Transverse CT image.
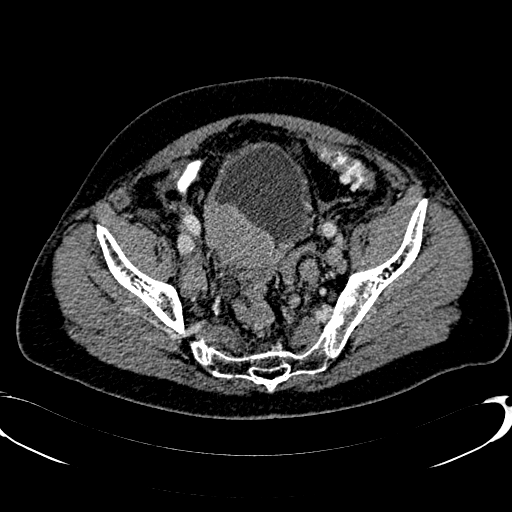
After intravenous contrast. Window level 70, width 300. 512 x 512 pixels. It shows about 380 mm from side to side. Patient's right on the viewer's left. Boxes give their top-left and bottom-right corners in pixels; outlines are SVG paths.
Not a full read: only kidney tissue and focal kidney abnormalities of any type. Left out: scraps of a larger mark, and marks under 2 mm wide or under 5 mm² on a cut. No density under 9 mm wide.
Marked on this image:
No kidney is on this slice, which lies roughly 11 cm below the level of the kidneys.